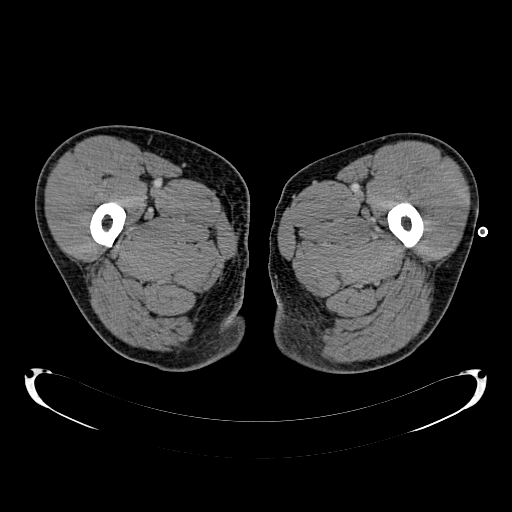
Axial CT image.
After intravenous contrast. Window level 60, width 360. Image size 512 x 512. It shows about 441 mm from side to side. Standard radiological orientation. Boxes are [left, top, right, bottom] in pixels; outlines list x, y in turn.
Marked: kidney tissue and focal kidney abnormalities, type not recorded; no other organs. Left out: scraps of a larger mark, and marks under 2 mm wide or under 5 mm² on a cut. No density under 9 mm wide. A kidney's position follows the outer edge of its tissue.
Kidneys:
No kidney is on this slice, which lies about 26 cm below the level of the kidneys.